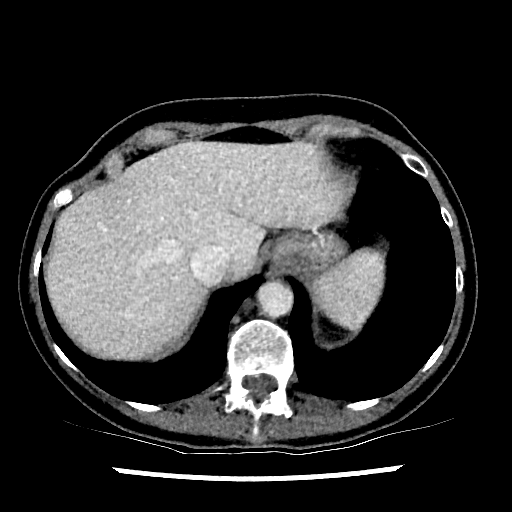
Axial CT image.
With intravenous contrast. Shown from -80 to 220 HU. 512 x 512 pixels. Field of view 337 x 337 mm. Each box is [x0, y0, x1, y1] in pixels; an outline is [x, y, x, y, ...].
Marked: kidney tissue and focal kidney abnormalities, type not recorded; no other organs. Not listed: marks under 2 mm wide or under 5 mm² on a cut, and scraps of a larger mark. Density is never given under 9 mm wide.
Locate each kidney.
No kidney is on this slice, which lies less than 3 cm above the level of the kidneys.
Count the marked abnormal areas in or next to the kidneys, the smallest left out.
None.